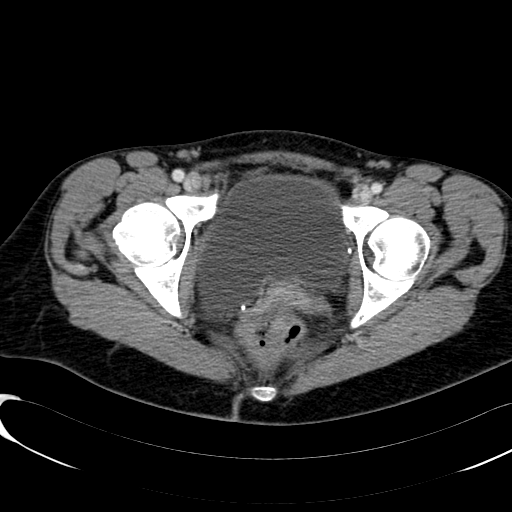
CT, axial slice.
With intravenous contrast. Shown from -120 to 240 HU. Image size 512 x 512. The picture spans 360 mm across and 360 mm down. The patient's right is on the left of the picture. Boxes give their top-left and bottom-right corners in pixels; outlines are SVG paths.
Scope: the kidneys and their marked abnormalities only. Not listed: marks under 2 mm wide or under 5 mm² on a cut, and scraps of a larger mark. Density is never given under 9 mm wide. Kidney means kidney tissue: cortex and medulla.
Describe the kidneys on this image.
This slice is about 16 cm below the level of the kidneys and shows no kidney.